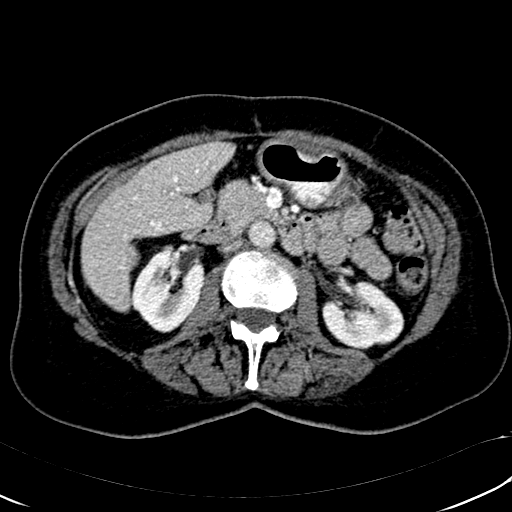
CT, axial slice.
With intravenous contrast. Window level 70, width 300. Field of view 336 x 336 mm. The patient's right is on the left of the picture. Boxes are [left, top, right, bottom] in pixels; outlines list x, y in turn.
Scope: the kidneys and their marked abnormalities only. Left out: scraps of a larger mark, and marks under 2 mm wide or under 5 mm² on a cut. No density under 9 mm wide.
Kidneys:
Right kidney tissue: [130, 243, 206, 334], cut through its interpolar region. Left kidney [322, 280, 406, 350], at the level of its interpolar region.
No abnormality is recorded in either kidney on this cut.